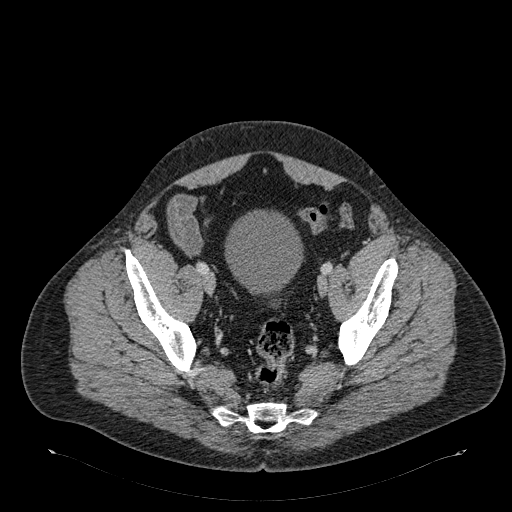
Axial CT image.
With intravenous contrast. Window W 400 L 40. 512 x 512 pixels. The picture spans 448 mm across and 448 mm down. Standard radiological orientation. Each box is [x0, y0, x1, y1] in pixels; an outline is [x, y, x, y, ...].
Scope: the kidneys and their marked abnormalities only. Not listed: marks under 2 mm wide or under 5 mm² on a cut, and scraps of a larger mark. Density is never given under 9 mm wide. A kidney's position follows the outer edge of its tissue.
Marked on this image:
The slice lies below the level of the kidneys, by roughly 15 cm; no kidney tissue is cut.